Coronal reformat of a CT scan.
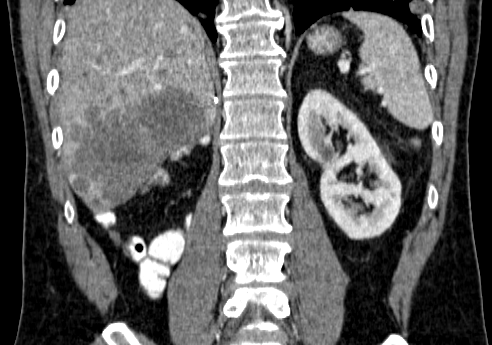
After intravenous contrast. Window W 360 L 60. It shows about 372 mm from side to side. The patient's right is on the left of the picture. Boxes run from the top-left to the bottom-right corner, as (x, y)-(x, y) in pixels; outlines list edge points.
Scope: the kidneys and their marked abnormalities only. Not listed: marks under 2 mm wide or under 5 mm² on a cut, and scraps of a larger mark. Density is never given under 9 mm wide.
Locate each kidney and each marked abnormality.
The right kidney is absent. Left kidney tissue: outline (316, 89) (321, 91) (327, 91) (330, 95) (338, 99) (346, 107) (348, 107) (358, 117) (380, 147) (386, 161) (392, 167) (393, 172) (397, 175) (401, 183) (401, 206) (397, 218) (388, 230) (376, 238) (363, 238) (361, 240) (349, 238) (337, 226) (321, 200) (320, 179) (324, 168) (320, 163) (314, 161) (306, 153) (298, 133) (298, 115) (302, 103) (306, 96) (311, 91) (314, 91).
- Lesion of the left kidney, medial interpolar region, 15 mm, at (316, 142)-(334, 162); about 25 HU inside, lower than the kidney tissue beside it (about 120 HU).